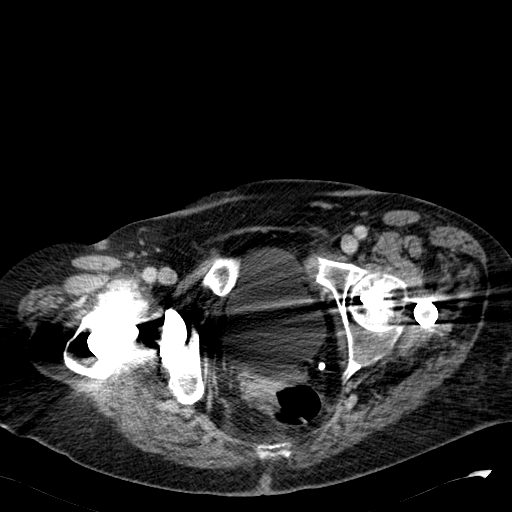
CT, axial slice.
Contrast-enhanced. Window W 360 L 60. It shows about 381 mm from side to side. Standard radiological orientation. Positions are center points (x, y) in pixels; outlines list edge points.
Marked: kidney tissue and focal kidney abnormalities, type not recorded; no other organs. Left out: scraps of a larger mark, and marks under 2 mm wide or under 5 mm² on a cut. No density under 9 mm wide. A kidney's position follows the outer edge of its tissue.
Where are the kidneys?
No kidney is on this slice, which lies about 15 cm below the level of the kidneys.
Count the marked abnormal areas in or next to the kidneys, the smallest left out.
None.